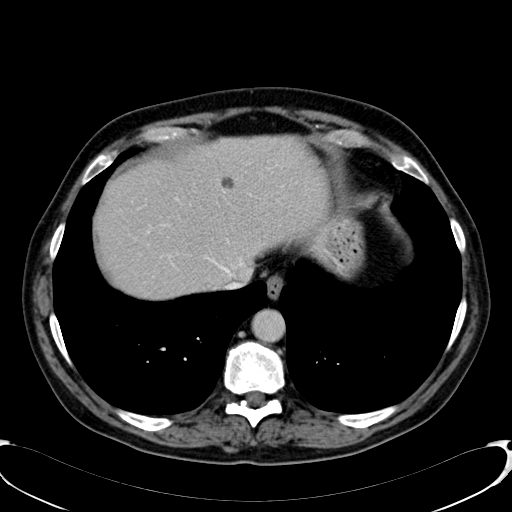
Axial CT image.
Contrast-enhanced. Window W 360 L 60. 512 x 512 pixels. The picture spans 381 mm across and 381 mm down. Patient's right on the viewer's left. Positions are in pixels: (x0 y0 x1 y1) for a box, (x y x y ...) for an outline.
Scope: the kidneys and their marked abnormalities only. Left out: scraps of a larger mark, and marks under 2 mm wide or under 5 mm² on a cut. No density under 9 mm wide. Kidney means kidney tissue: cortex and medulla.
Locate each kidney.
The slice lies above the level of the kidneys, by roughly 7 cm; no kidney tissue is cut.
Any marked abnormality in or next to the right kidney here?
No.
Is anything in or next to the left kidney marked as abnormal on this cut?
No.